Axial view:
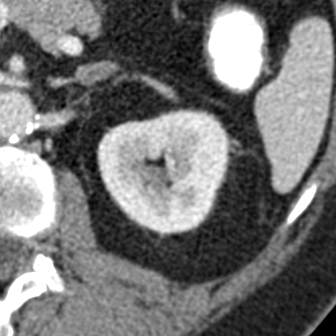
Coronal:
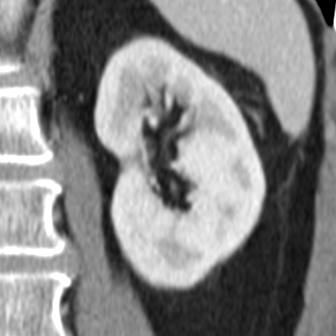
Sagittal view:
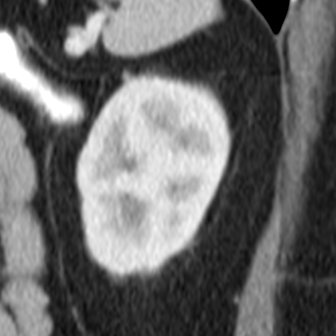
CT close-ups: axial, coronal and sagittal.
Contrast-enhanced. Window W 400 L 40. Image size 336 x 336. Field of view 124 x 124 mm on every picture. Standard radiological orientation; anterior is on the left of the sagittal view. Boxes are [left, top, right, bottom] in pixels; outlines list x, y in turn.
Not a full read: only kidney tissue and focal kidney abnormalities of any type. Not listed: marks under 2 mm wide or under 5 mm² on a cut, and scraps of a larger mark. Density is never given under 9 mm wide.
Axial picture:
Left kidney tissue: outline [177, 111, 204, 111, 217, 117, 225, 130, 225, 134, 229, 142, 229, 159, 227, 161, 225, 175, 219, 185, 219, 189, 215, 197, 215, 203, 201, 224, 184, 232, 157, 232, 132, 220, 120, 208, 104, 184, 100, 173, 100, 162, 98, 159, 100, 153, 100, 141, 106, 133, 125, 123, 151, 123, 157, 117, 161, 117, 167, 113, 175, 113], at the level of its upper pole.
No focal lesion is recorded in the left kidney on this cut.
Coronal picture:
Left kidney tissue: outline [142, 37, 159, 38, 170, 43, 183, 55, 200, 64, 220, 82, 235, 101, 247, 121, 249, 132, 266, 178, 265, 197, 258, 220, 243, 244, 228, 258, 217, 264, 205, 278, 190, 290, 156, 289, 139, 277, 123, 252, 112, 222, 112, 202, 114, 199, 116, 183, 119, 174, 122, 171, 122, 165, 99, 138, 94, 124, 94, 112, 100, 89, 100, 80, 107, 63, 115, 52, 125, 44].
No focal abnormality is marked in the left kidney on this image.
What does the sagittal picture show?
Left kidney tissue: outline [151, 74, 171, 77, 193, 86, 202, 87, 214, 96, 222, 108, 228, 129, 230, 138, 228, 156, 218, 189, 207, 209, 203, 221, 190, 242, 179, 253, 170, 258, 160, 270, 154, 273, 145, 277, 130, 276, 123, 279, 113, 279, 99, 268, 90, 254, 81, 220, 82, 207, 81, 194, 77, 183, 77, 161, 83, 145, 88, 139, 105, 102, 125, 81].
No focal abnormality is marked in the left kidney on this image.